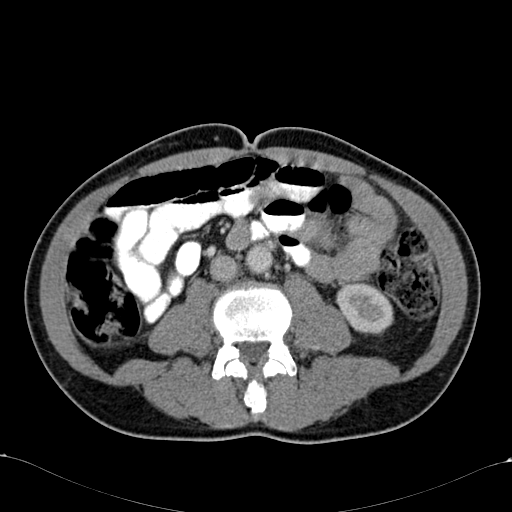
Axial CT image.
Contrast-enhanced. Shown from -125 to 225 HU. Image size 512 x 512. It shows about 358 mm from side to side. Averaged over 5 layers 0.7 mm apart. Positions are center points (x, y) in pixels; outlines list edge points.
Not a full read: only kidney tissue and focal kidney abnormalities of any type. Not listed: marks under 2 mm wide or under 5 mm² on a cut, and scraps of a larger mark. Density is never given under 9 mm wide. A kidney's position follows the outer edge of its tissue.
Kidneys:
No right kidney on this image. Left kidney tissue: outline (356, 283) (360, 283) (361, 285) (369, 285) (376, 287) (384, 295) (388, 297) (390, 304) (393, 307) (393, 323) (382, 335) (372, 335) (371, 333) (363, 333) (353, 329) (350, 326) (348, 320) (343, 315) (342, 311) (340, 310) (338, 301) (336, 300) (339, 290) (342, 287) (348, 285) (355, 285), cut through its lower third.
The left kidney shows no marked focal abnormality here.